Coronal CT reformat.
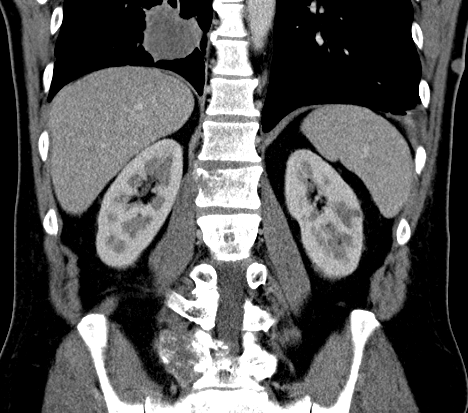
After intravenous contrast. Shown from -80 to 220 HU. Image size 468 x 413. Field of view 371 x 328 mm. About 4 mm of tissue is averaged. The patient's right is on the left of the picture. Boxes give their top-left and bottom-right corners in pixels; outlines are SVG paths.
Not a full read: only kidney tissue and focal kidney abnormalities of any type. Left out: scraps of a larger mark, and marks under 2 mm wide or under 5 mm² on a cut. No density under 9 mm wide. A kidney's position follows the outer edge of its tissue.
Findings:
Right kidney tissue: outline M168 138L179 143L183 151V173L181 177V182L178 187L176 197L172 205V208L168 214V217L153 239L130 266L127 268L109 266L101 260L96 252V234L99 229L98 217L103 199L112 183L142 151L155 142Z. Left kidney tissue: outline M301 149H309L314 152L324 159L333 168L351 190L355 193L363 213V244L359 264L351 274L344 277H337L334 280L324 275L320 269L311 262L309 256L302 246L301 231L297 220L291 215L288 209V203L286 200V166L292 153L296 150Z.
Left renal focal lesion, at x1=315 y1=267 x2=321 y2=272; seen only at its margin on this cut.
No focal lesion is recorded in the right kidney on this cut.